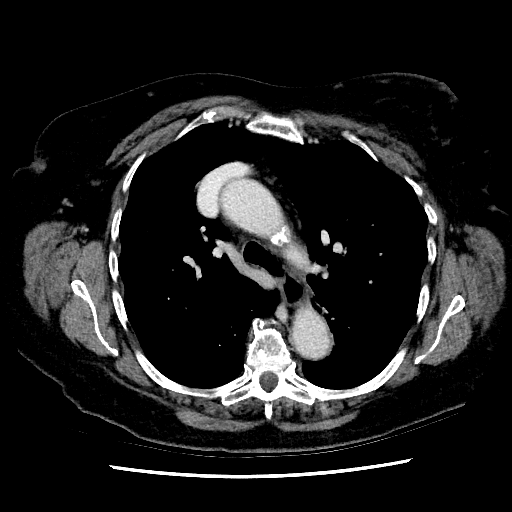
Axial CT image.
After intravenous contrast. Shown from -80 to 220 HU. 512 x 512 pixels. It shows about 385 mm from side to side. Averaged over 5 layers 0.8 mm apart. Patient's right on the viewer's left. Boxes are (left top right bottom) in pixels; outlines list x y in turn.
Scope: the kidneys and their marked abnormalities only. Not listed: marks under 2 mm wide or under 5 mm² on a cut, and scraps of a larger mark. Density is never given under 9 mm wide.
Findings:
No kidney is on this slice, which lies about 12 cm above the level of the kidneys.